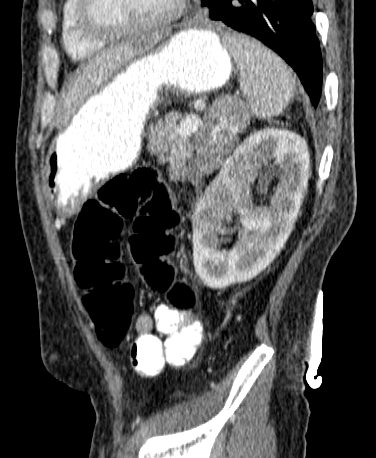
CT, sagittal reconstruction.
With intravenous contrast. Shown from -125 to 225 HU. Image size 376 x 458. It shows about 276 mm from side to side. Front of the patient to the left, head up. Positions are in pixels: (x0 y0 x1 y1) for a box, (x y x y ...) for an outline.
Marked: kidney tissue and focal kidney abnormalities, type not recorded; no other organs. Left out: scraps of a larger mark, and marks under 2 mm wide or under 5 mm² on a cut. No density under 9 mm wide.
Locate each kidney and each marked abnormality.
Left kidney tissue: outline (264 129 273 129 275 131 289 131 291 133 296 133 303 137 305 145 308 148 308 152 310 155 307 188 306 191 302 194 303 196 301 199 301 204 299 206 292 229 287 236 288 238 268 265 253 278 250 278 245 282 233 282 222 288 212 288 206 282 198 277 194 263 192 221 195 209 198 203 204 197 212 182 232 158 232 154 249 137).
No abnormality is recorded in the left kidney on this cut.